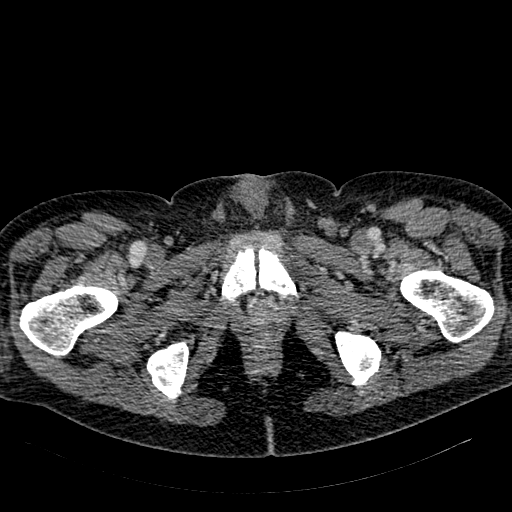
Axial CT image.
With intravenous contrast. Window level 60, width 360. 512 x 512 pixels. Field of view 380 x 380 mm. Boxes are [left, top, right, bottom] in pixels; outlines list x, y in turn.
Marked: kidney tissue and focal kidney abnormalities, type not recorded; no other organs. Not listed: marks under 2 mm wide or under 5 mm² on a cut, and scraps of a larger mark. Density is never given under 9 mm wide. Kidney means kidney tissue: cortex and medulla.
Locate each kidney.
This slice is about 20 cm below the level of the kidneys and shows no kidney.
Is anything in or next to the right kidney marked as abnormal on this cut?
No.
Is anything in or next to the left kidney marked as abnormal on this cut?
No.